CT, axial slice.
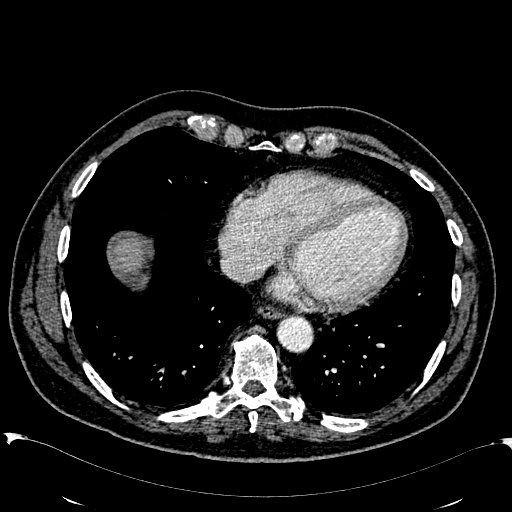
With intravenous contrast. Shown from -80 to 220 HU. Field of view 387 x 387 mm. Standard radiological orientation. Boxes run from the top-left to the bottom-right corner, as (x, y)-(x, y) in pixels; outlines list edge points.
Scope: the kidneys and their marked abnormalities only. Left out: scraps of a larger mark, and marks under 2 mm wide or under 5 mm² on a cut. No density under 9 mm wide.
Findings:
This slice is roughly 6 cm above the level of the kidneys and shows no kidney.